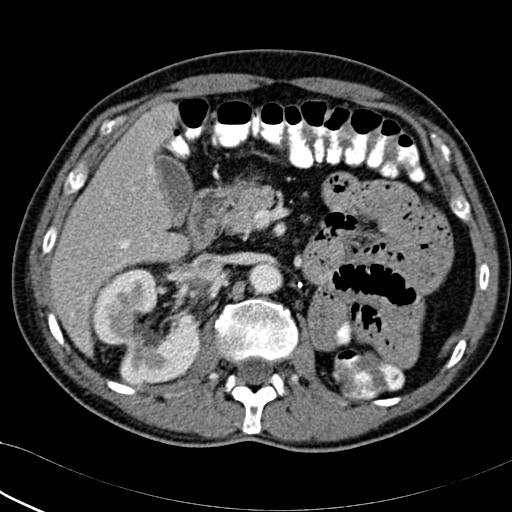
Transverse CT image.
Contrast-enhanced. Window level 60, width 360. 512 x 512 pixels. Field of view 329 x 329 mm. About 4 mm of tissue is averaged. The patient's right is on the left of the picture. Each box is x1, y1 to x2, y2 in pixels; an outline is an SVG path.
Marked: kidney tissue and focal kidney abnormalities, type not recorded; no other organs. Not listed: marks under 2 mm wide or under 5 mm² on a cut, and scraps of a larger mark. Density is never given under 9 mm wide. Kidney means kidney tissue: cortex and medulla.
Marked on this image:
Right kidney tissue: outline M130 271H143L149 273L153 278V283L156 291V306L152 311H149L143 315L136 326V330L133 337L134 339L144 344H160L170 335L177 326V321L181 320L184 316L193 315L197 323L200 341L199 352L195 353L193 361L190 365L186 366L178 374L171 377V379H167L166 382H146V383L150 384H133L132 382H131L130 385L127 380H123L121 373L124 354H126L125 345L110 344L104 342L100 339L96 332L95 310L102 290L116 276Z, cut through its middle third. There is no left kidney.